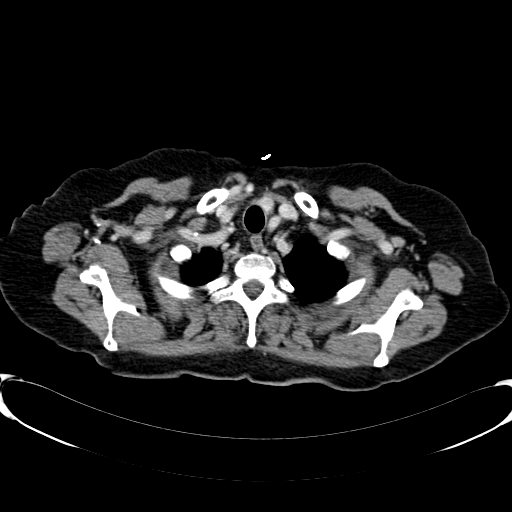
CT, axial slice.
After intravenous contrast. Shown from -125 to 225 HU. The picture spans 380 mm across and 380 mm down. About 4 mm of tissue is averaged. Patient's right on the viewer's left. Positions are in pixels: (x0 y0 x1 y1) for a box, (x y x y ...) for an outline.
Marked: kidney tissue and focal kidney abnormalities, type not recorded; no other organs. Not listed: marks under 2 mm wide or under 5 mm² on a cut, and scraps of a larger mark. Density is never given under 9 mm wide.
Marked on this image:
No kidney is on this slice, which lies roughly 28 cm above the level of the kidney.